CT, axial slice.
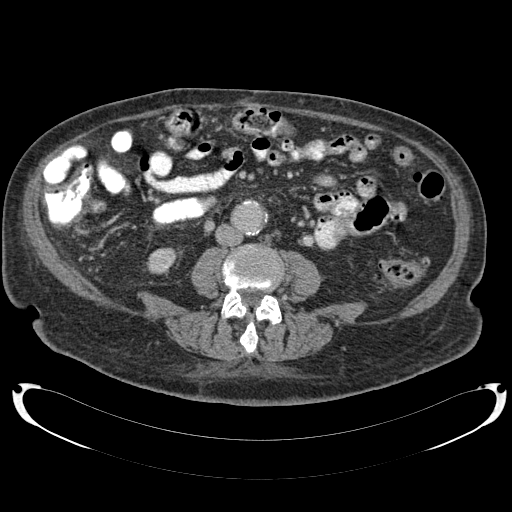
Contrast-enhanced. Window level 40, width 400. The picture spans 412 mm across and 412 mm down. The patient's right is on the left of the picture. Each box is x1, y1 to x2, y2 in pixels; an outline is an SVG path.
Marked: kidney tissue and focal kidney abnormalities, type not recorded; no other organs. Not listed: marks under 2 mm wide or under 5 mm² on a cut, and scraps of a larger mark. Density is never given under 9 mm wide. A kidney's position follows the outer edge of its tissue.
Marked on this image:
The right renal parenchyma is at x1=146 y1=245 x2=178 y2=277, at the level of its lower third. This cut lies at the very end of the left kidney.
The right kidney shows no marked focal lesion here.